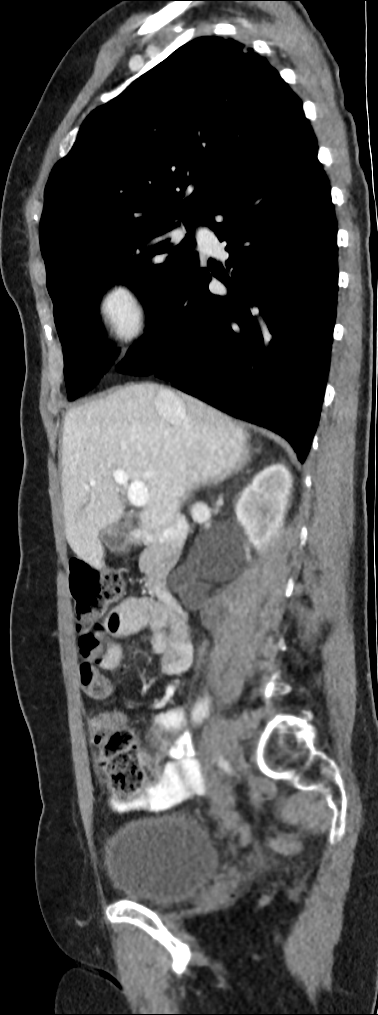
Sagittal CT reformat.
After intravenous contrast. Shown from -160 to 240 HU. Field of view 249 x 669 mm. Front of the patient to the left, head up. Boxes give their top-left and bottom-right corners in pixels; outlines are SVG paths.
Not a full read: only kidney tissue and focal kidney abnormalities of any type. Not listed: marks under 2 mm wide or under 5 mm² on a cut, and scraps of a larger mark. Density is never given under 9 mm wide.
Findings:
Right kidney tissue: outline M273 463L285 464L290 469L293 480L292 490L286 516L278 536L274 539L268 548L257 549L243 522L238 519V502L243 495L244 491L252 483L256 475Z.
No focal abnormality is marked in the right kidney on this image.